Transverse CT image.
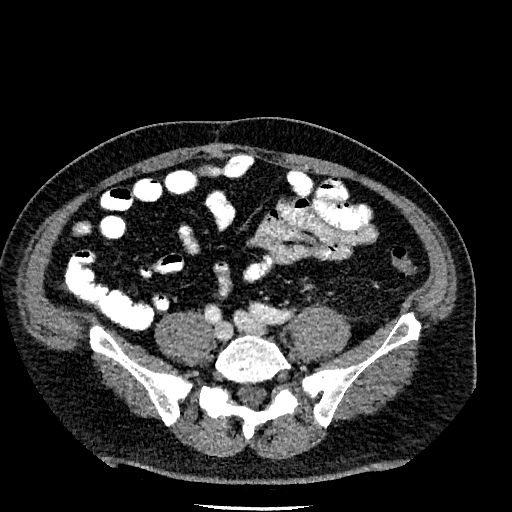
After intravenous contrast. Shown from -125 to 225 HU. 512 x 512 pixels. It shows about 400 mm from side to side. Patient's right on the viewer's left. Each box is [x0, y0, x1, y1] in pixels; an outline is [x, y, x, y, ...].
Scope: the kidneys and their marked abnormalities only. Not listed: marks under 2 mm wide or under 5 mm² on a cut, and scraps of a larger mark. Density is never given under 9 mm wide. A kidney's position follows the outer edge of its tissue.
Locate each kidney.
No kidney is on this slice, which lies about 4 cm below the level of the kidney.
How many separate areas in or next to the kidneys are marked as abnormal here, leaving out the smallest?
None.